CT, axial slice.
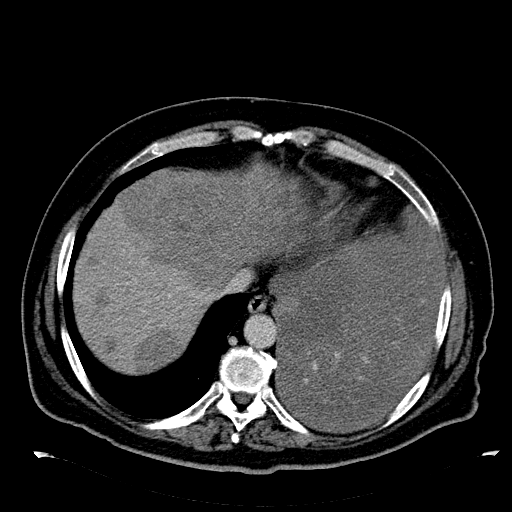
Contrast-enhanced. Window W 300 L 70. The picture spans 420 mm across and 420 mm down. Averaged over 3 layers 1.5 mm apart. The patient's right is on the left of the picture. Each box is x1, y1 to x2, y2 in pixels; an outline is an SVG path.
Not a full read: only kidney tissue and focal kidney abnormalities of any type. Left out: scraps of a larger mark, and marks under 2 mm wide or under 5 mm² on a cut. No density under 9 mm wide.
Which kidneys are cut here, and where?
The slice lies above the level of the kidneys, by about 8 cm; no kidney tissue is cut.
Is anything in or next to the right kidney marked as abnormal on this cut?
No.
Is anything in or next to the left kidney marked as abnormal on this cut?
No.